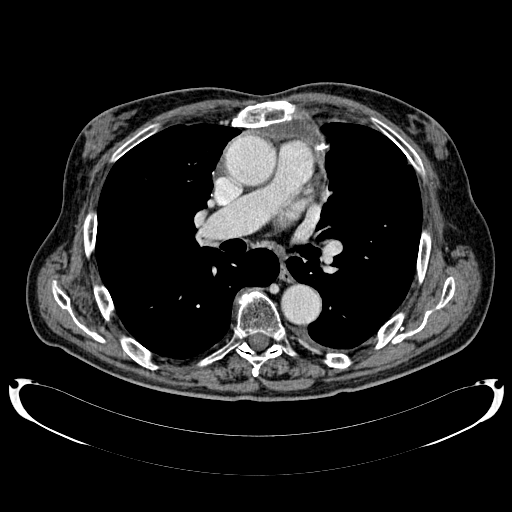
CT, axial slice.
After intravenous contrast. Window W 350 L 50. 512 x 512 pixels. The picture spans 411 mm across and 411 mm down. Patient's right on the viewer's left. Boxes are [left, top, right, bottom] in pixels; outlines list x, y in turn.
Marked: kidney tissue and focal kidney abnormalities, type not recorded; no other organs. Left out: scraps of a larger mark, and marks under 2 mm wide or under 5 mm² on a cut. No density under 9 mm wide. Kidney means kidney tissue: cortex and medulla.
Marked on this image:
The slice lies above the level of the kidneys, by about 15 cm; no kidney tissue is cut.